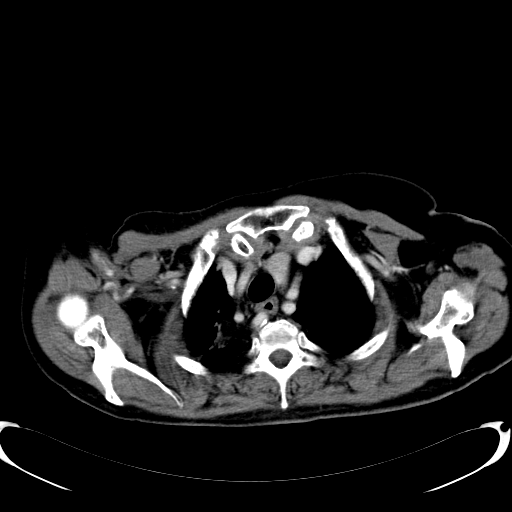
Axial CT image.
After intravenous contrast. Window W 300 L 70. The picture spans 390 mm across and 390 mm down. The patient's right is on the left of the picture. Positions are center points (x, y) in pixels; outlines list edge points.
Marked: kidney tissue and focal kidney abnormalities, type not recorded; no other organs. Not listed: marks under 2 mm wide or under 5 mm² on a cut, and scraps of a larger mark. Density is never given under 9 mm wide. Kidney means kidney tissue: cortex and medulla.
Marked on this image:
The slice lies above the level of the kidney, by about 24 cm; no kidney tissue is cut.